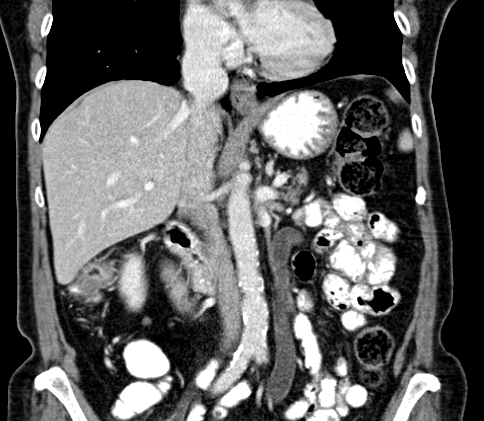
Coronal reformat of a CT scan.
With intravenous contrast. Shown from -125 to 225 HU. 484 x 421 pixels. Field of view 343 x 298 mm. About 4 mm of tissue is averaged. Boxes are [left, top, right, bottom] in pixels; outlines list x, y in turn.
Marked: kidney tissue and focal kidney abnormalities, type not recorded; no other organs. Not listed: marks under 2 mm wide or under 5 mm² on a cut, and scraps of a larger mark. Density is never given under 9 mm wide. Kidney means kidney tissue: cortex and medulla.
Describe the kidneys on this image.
Right kidney [118, 254, 147, 311]. No left kidney on this image.
No focal abnormality is marked in the right kidney on this image.